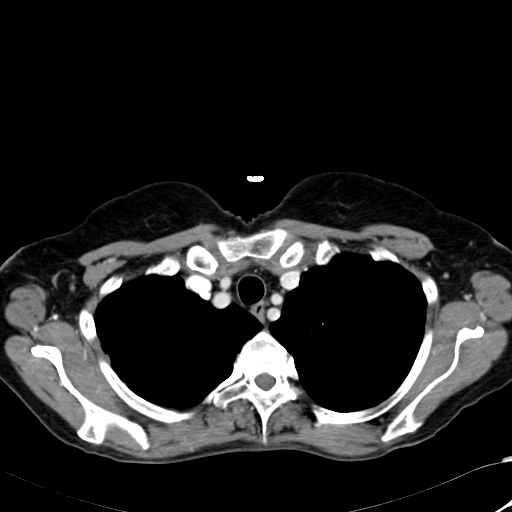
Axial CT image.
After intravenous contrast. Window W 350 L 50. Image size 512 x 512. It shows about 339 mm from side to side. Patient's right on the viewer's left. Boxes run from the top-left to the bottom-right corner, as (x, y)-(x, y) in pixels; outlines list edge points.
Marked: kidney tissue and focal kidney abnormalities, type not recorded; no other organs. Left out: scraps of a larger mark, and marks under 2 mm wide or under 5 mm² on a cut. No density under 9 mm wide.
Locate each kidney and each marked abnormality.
This slice is roughly 23 cm above the level of the kidney and shows no kidney.